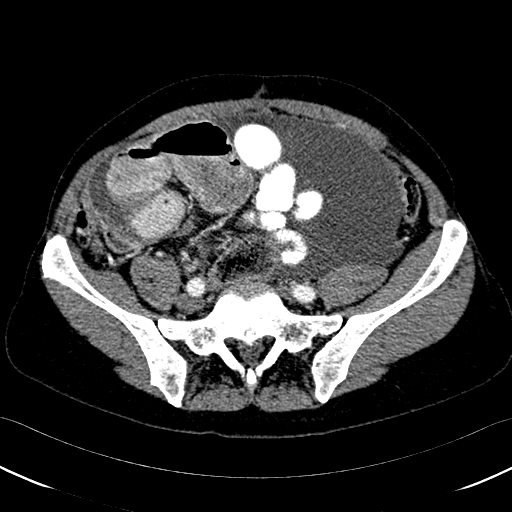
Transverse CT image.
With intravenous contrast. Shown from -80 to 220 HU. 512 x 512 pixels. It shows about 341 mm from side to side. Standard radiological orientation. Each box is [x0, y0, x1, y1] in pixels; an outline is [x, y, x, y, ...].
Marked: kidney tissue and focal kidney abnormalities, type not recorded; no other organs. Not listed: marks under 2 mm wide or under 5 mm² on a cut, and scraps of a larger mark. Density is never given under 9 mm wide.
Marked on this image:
This slice is roughly 8 cm below the level of the kidneys and shows no kidney.